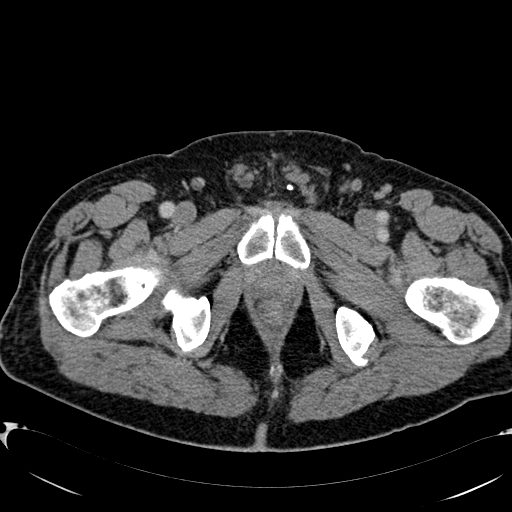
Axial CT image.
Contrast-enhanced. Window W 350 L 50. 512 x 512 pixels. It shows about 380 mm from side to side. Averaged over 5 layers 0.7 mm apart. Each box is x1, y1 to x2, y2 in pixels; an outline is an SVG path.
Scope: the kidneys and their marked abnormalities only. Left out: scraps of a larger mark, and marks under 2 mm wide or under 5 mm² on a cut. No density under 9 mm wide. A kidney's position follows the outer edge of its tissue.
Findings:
The slice lies below the level of the kidney, by about 21 cm; no kidney tissue is cut.